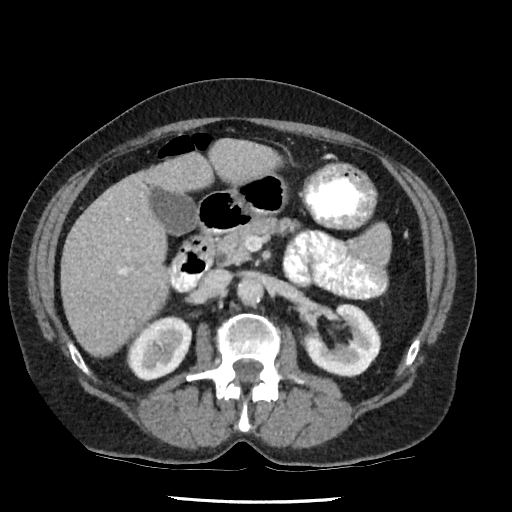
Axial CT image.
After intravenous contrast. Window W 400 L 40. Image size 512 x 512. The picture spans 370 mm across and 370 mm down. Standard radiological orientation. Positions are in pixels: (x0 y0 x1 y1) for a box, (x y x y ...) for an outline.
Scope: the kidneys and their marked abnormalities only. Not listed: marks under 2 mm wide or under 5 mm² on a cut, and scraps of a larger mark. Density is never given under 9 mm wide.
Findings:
Right kidney (127 316 194 382); the slice crosses its upper third. The left renal parenchyma is at (303 303 382 377), cut through its middle third.
No focal abnormality is recorded in either kidney on this cut.